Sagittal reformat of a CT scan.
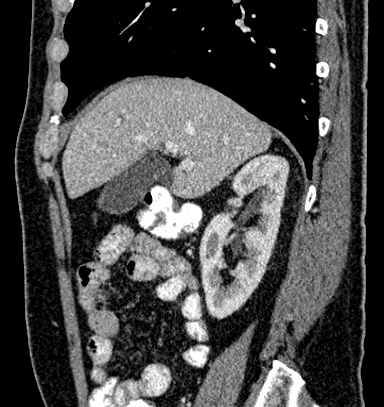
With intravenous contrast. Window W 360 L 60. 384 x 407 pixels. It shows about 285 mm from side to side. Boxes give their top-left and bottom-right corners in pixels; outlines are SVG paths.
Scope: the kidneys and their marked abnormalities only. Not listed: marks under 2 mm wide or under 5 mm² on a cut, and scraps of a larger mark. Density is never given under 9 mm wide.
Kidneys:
The right renal parenchyma is at x1=198 y1=154 x2=291 y2=320.
No focal abnormality is marked in the right kidney on this image.